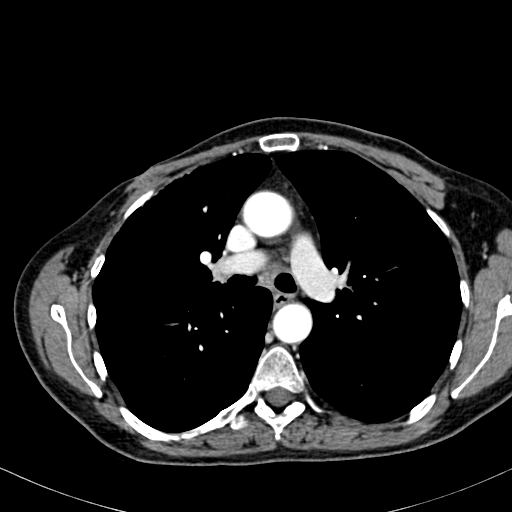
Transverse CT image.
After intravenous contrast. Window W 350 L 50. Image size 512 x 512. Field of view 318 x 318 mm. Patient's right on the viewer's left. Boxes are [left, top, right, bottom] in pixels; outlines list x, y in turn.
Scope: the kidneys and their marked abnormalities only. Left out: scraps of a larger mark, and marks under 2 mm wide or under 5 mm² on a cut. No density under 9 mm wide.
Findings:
This slice is roughly 15 cm above the level of the kidneys and shows no kidney.